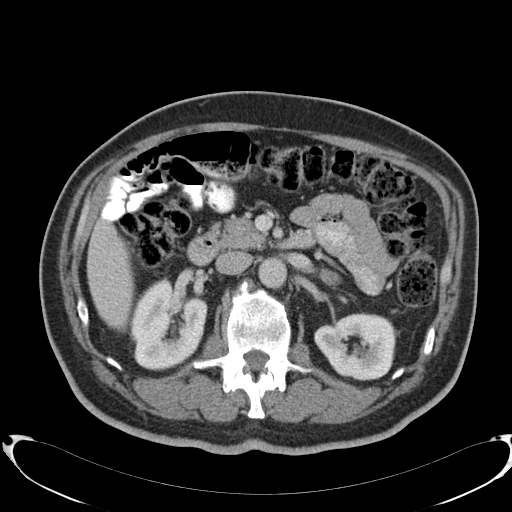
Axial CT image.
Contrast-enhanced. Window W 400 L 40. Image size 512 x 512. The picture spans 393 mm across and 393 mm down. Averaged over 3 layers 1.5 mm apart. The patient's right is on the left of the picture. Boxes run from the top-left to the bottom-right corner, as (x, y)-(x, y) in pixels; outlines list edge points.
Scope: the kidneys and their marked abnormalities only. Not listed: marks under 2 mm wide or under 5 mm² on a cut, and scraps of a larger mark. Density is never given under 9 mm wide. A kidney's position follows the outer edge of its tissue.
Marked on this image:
Right kidney (130, 278)-(209, 369). Left kidney (313, 312)-(397, 381).
No focal abnormality is marked in either kidney on this image.